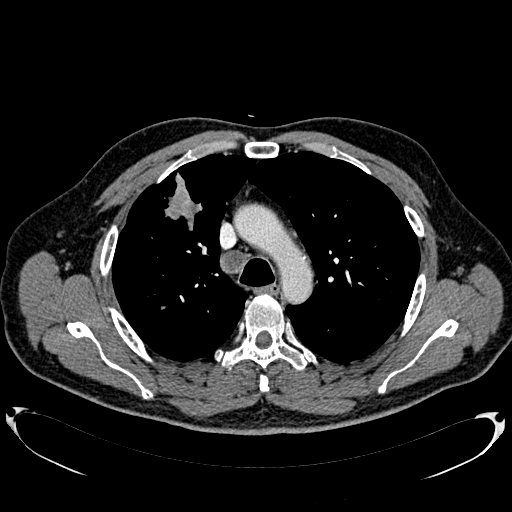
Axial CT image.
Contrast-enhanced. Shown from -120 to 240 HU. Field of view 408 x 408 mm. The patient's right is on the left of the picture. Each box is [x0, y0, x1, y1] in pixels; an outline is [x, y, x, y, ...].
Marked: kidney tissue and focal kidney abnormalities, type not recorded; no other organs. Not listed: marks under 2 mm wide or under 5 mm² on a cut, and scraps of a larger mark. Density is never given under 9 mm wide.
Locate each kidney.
The slice lies above the level of the kidneys, by about 22 cm; no kidney tissue is cut.
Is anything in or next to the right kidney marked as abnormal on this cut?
No.
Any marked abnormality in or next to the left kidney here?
No.